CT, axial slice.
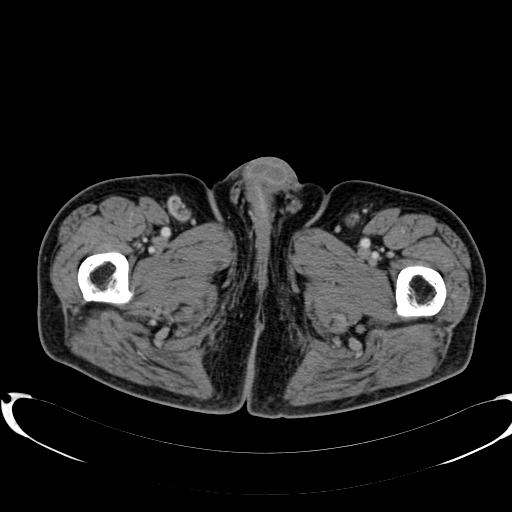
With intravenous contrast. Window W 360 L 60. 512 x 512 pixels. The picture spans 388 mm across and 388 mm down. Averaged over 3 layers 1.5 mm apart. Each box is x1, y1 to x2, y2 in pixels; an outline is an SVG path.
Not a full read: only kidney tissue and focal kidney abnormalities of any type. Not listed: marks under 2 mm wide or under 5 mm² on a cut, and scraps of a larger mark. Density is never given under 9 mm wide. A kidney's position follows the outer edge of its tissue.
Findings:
No kidney is on this slice, which lies roughly 23 cm below the level of the kidneys.